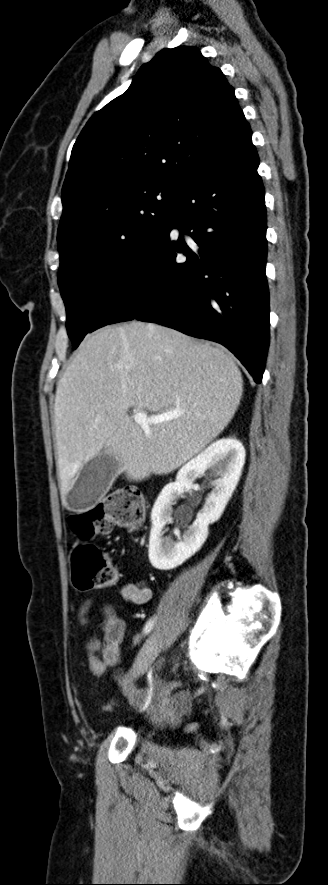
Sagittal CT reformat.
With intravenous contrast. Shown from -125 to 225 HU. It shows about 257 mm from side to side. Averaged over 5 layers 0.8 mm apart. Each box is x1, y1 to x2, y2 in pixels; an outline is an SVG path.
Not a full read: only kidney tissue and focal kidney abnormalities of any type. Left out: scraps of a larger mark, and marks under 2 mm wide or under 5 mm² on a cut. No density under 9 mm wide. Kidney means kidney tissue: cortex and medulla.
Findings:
The right renal parenchyma is at x1=146 y1=436 x2=248 y2=571.
No focal abnormality is marked in the right kidney on this image.